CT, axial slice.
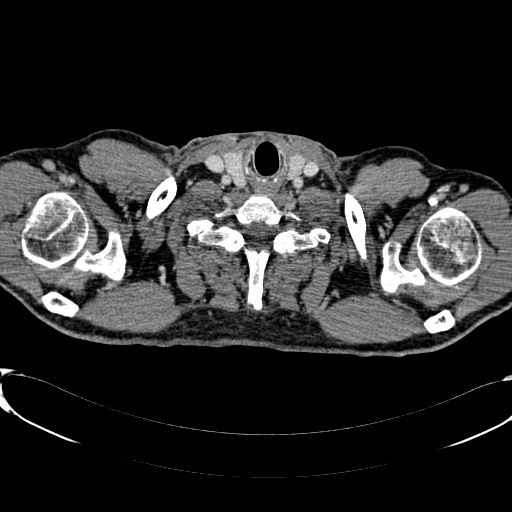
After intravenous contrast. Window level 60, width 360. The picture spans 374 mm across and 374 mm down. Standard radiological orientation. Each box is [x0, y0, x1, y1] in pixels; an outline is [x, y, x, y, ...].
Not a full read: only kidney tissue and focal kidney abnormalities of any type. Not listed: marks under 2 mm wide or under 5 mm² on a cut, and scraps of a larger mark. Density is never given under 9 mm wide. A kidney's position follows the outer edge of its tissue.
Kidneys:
The slice lies above the level of the kidneys, by roughly 27 cm; no kidney tissue is cut.